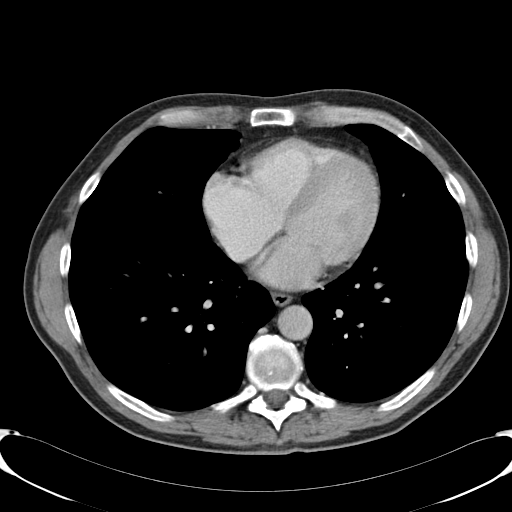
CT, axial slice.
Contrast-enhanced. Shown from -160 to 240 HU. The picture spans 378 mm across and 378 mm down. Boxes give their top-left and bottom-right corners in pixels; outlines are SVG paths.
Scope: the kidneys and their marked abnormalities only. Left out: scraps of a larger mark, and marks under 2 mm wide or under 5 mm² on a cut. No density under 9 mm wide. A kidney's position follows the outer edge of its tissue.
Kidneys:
The slice lies above the level of the kidney, by about 10 cm; no kidney tissue is cut.